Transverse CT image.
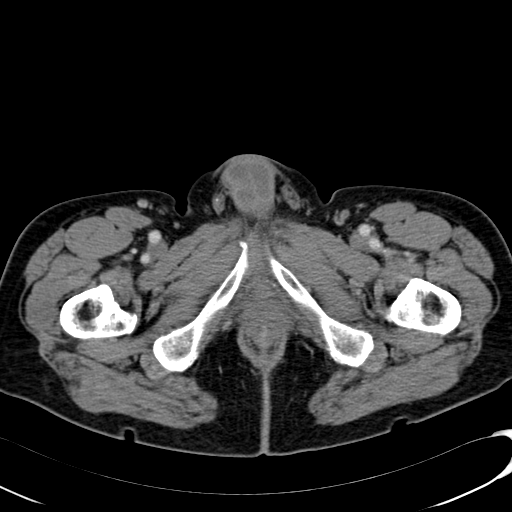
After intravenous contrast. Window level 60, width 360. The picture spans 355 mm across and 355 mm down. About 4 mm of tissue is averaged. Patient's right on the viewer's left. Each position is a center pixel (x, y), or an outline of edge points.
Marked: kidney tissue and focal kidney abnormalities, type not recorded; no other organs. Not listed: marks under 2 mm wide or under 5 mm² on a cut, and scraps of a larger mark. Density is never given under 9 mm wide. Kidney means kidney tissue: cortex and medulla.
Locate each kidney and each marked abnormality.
No kidney is on this slice, which lies roughly 21 cm below the level of the kidneys.